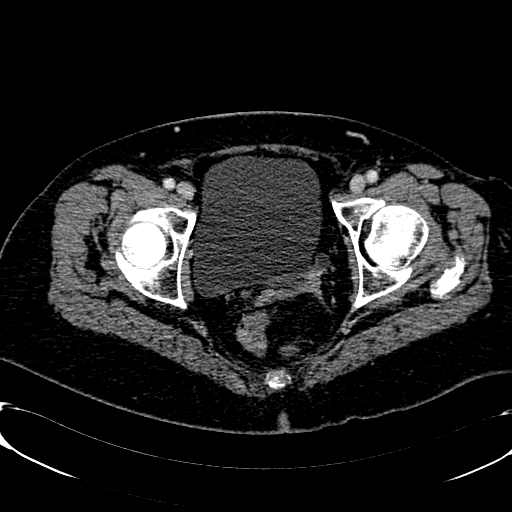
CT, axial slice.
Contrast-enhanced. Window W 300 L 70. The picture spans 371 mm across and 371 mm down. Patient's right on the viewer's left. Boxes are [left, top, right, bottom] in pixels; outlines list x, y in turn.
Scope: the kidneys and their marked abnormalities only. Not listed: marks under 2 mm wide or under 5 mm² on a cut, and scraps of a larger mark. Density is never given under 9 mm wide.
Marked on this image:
This slice is about 15 cm below the level of the kidneys and shows no kidney.